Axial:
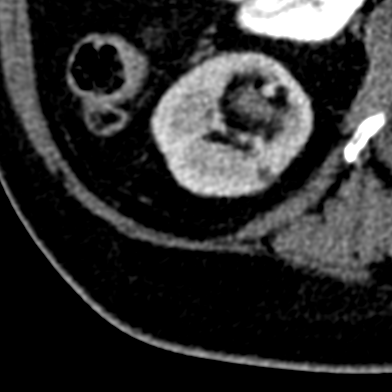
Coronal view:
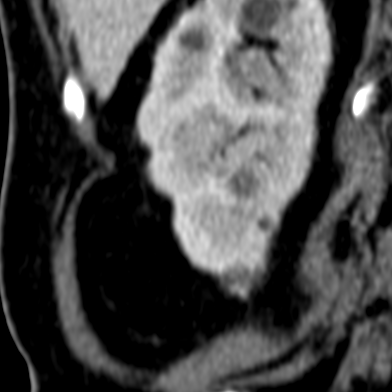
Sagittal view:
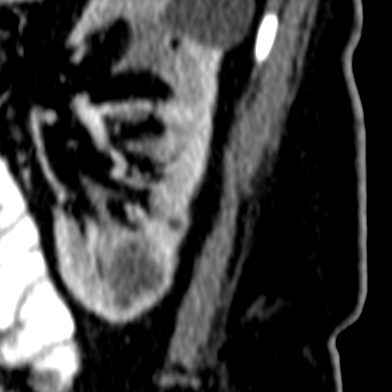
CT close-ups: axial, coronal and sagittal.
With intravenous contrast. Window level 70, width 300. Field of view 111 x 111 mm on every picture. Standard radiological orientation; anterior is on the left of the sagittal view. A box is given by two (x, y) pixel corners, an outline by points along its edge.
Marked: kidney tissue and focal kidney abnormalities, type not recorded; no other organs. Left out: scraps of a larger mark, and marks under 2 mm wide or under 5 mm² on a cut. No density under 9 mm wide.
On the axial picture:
The right renal parenchyma is at (151, 50)-(316, 199).
Focal abnormality of the right kidney, posteromedial part, 6 x 4 mm, at (253, 162)-(274, 182).
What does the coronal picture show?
Right kidney tissue: outline (200, 0) (247, 0) (242, 10) (241, 20) (252, 32) (241, 38) (239, 53) (245, 68) (254, 75) (270, 67) (280, 54) (282, 43) (271, 38) (271, 30) (280, 15) (290, 6) (282, 0) (319, 0) (329, 31) (329, 64) (315, 115) (315, 145) (301, 187) (278, 223) (276, 225) (269, 221) (259, 221) (257, 223) (257, 226) (261, 231) (272, 232) (272, 245) (262, 282) (254, 292) (241, 293) (224, 287) (207, 276) (187, 257) (184, 245) (177, 232) (171, 200) (155, 184) (143, 133) (143, 113) (157, 54) (177, 21) (cut off by the picture's edge).
The right kidney has a focal abnormality of 7 x 6 mm, lateral upper pole, at (180, 28)-(207, 53).
The right kidney has a focal abnormality of 8 x 7 mm, at (229, 166)-(258, 199).
Focal abnormality of the right kidney, at (239, 0)-(293, 40); partly outside the picture.
Right renal focal abnormality, at (254, 218)-(275, 233); smaller than 5 mm in this plane.
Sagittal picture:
Right kidney tissue: in two parts, outline (185, 36) (204, 45) (213, 45) (221, 52) (211, 143) (200, 183) (184, 225) (176, 221) (170, 221) (167, 224) (172, 231) (181, 231) (182, 233) (179, 256) (169, 293) (153, 302) (133, 321) (122, 326) (110, 326) (97, 317) (73, 293) (62, 272) (56, 245) (57, 213) (67, 225) (82, 230) (87, 226) (128, 226) (134, 223) (132, 217) (147, 212) (155, 185) (156, 142) (159, 126) (169, 84) and outline (94, 0) (171, 0) (166, 6) (161, 18) (161, 21) (166, 25) (168, 32) (163, 35) (136, 35) (124, 24) (112, 24) (96, 34) (85, 36) (80, 45) (70, 44) (69, 37) (77, 26) (78, 20) (87, 12) (cut off by the picture's edge).
The right kidney has a focal abnormality of 18 x 13 mm, lower pole, outline (130, 247) (137, 247) (141, 250) (149, 265) (158, 275) (158, 279) (156, 283) (135, 293) (131, 298) (128, 309) (121, 310) (116, 298) (116, 260) (123, 251).
Focal abnormality of the right kidney, at (158, 0)-(256, 53); partly outside the picture.
Right renal focal abnormality, at (165, 219)-(182, 233); smaller than 5 mm in this plane.
Axial (253, 162)-(274, 182), coronal (254, 218)-(275, 233) and sagittal (165, 219)-(182, 233) show the same focal abnormality: right kidney, posteromedial part, at the junction of the lower pole and interpolar region, transverse 5 mm, AP 5 mm, craniocaudal 3 mm.